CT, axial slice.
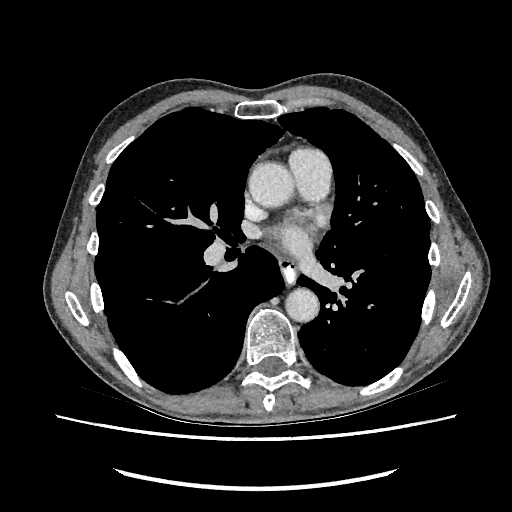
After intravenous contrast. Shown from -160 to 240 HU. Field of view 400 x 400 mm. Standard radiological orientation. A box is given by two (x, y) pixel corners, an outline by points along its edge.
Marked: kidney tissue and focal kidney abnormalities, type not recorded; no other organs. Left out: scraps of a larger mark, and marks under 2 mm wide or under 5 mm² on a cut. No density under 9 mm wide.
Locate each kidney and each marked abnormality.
This slice is about 12 cm above the level of the kidneys and shows no kidney.